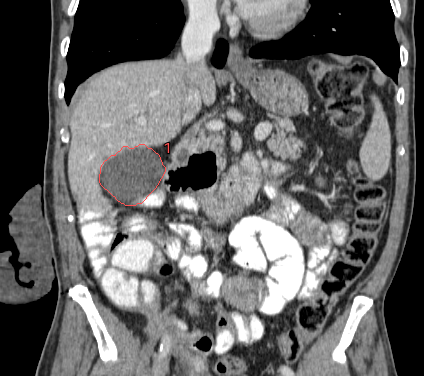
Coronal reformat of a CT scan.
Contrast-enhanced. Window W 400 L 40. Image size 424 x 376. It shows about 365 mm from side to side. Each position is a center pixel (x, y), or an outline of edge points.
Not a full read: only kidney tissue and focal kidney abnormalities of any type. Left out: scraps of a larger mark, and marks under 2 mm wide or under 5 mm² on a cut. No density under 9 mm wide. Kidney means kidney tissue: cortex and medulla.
No right kidney tissue is outlined on this cut, only the lesion. On the left, this cut meets only the lesion; it joins the kidney tissue on other slices.
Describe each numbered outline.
1. Lesion of the right kidney, 55 by 49 mm, attenuation near 15 HU.
Marked but not outlined on the picture:
Lesion of the left kidney, at center (320, 181); only its edge is cut here.